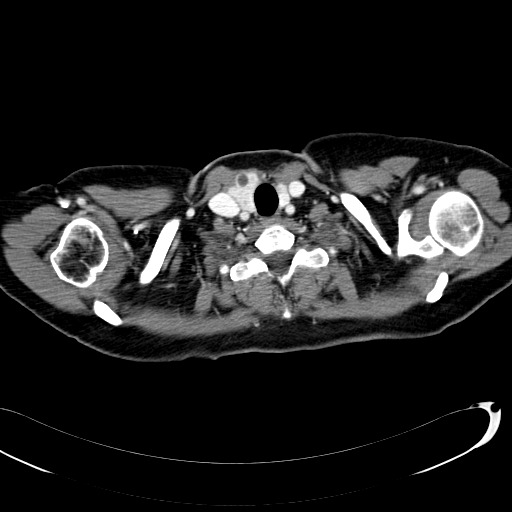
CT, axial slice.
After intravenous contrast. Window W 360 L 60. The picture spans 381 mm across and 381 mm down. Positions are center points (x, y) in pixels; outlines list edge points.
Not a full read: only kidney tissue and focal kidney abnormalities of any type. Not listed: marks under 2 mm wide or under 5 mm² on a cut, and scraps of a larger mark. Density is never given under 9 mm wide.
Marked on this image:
No kidney is on this slice, which lies roughly 27 cm above the level of the kidneys.